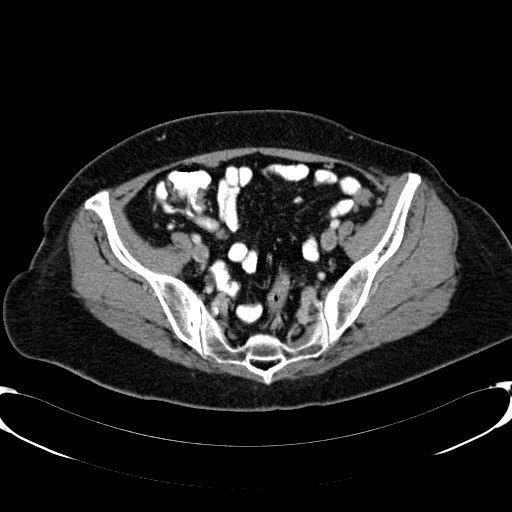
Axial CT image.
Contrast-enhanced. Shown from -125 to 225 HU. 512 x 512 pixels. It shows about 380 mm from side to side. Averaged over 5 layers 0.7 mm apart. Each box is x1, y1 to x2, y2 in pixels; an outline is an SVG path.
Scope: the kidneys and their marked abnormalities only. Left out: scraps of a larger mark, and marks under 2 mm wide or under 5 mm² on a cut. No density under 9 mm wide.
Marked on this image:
No kidney is on this slice, which lies roughly 8 cm below the level of the kidney.